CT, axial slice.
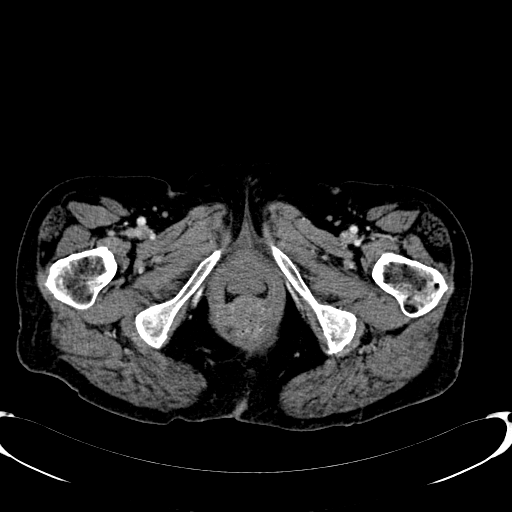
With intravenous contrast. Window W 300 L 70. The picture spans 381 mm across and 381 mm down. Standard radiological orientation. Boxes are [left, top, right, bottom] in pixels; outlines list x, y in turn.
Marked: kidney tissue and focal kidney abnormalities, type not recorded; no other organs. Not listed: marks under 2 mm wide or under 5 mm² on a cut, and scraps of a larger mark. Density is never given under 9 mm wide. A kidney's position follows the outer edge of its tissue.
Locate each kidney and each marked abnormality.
The slice lies below the level of the kidney, by about 18 cm; no kidney tissue is cut.